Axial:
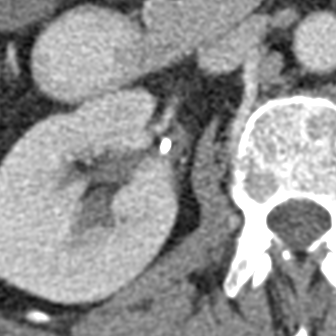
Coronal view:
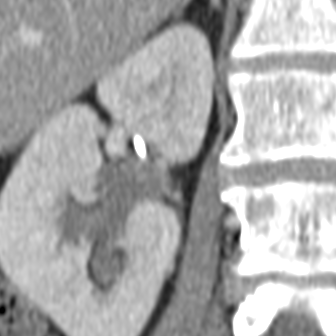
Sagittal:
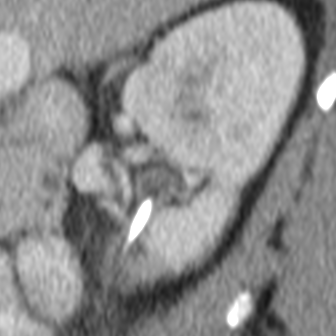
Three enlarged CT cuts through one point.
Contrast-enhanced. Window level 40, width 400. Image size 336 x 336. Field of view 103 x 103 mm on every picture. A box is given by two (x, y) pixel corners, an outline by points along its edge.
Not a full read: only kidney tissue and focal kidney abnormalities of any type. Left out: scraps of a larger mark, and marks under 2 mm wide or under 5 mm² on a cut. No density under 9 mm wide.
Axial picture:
Right kidney tissue: (0, 87)-(182, 309), at the level of its middle third.
No focal abnormality is marked in the right kidney on this image.
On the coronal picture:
Right kidney tissue: in two parts, outline (80, 106) (89, 106) (95, 112) (101, 114) (95, 146) (98, 176) (69, 200) (69, 205) (64, 212) (63, 233) (85, 256) (87, 261) (86, 268) (89, 272) (102, 284) (117, 267) (124, 257) (124, 236) (135, 207) (144, 205) (171, 207) (175, 212) (178, 223) (178, 244) (172, 259) (168, 263) (167, 274) (154, 300) (147, 320) (136, 335) (66, 335) (55, 321) (19, 288) (0, 256) (0, 201) (8, 179) (22, 152) (35, 135) (50, 121) and outline (176, 30) (196, 31) (207, 43) (213, 63) (213, 96) (202, 137) (202, 146) (183, 161) (174, 163) (164, 158) (152, 144) (110, 118) (103, 109) (101, 91) (109, 76) (125, 60) (151, 41) (160, 38) (166, 32).
No focal abnormality is marked in the right kidney on this image.
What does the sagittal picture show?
The right renal parenchyma is at (120, 0)-(309, 266).
The right kidney shows no marked focal abnormality here.